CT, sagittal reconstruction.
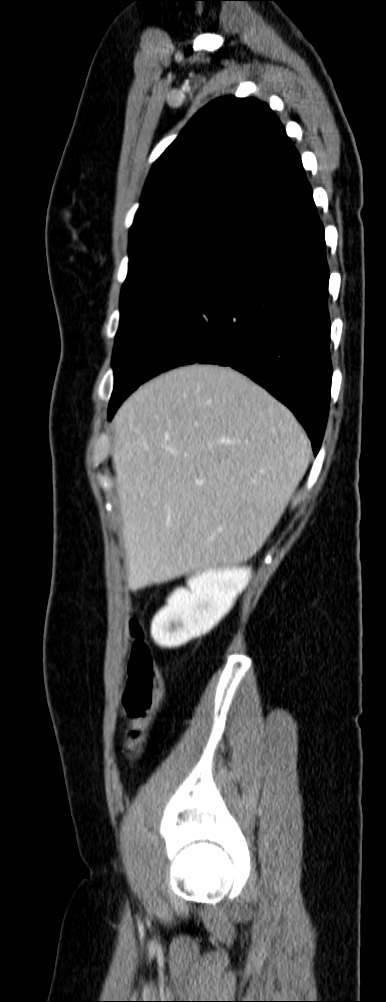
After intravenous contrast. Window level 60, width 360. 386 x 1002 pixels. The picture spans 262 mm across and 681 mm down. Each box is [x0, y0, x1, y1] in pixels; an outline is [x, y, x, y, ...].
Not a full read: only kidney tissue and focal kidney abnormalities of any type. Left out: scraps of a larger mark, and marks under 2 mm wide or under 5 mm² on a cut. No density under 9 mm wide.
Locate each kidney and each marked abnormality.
Right kidney [148, 564, 254, 649].
The right kidney shows no marked focal abnormality here.